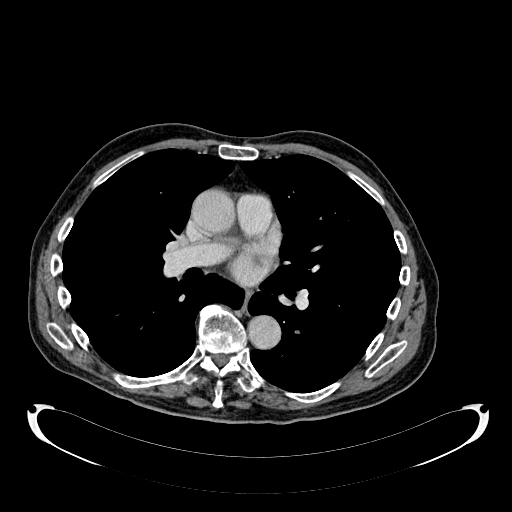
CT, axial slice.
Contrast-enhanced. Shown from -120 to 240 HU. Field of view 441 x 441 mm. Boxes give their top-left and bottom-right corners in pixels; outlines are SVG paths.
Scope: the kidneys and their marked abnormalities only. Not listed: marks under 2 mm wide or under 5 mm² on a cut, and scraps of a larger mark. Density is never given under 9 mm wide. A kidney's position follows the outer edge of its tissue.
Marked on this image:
This slice is roughly 12 cm above the level of the kidneys and shows no kidney.